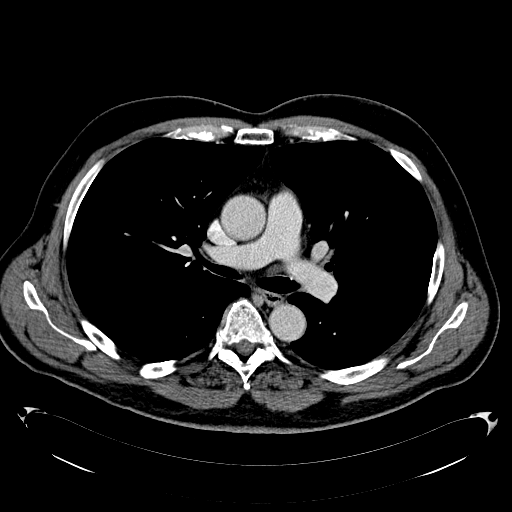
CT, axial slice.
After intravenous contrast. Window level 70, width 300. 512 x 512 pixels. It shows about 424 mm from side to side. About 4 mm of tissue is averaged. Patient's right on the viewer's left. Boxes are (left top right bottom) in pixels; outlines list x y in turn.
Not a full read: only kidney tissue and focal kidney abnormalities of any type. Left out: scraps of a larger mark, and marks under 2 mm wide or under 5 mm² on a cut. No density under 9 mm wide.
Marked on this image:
No kidney is on this slice, which lies about 16 cm above the level of the kidney.